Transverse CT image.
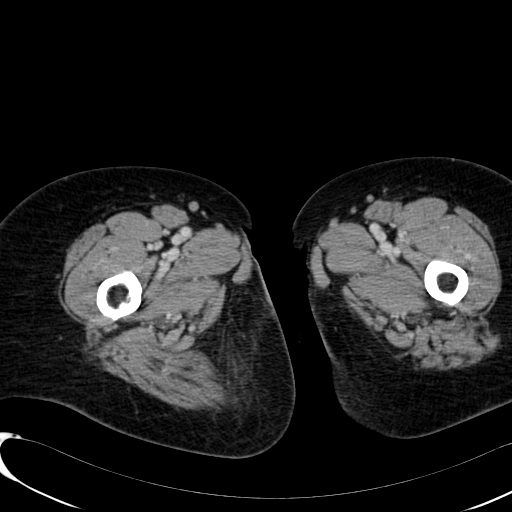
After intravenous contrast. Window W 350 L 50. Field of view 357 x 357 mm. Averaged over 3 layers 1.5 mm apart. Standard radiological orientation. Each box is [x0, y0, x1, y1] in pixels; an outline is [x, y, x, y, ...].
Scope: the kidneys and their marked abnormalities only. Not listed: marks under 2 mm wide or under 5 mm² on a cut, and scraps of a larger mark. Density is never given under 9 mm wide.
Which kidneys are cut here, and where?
No kidney is on this slice, which lies about 24 cm below the level of the kidneys.
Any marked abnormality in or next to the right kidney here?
No.
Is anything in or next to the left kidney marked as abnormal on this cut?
No.